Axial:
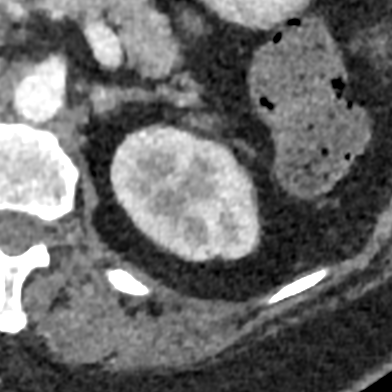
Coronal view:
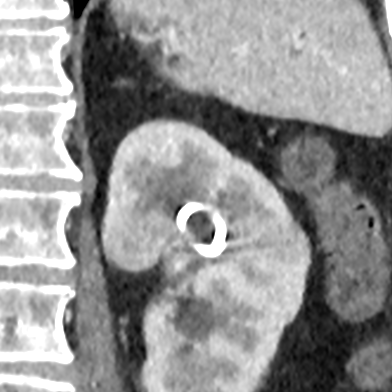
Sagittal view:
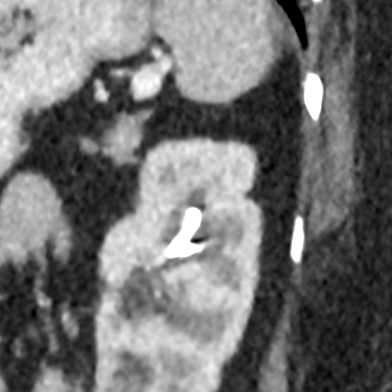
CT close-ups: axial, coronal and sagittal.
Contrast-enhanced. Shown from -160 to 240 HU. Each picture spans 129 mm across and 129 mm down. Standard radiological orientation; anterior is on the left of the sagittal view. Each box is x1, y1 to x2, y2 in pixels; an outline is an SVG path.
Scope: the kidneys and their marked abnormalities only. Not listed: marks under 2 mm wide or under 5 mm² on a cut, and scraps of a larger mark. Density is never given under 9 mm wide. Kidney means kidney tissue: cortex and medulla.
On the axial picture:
Left kidney tissue: x1=109 y1=123 x2=265 y2=263; the slice crosses its upper third.
The left kidney shows no marked lesion here.
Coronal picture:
The left renal parenchyma is at x1=98 y1=115 x2=313 y2=391 (cut off by the picture's edge).
No focal abnormality is marked in the left kidney on this image.
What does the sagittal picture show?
The left renal parenchyma is at x1=92 y1=135 x2=266 y2=391 (cut off by the picture's edge).
No lesion is recorded in the left kidney on this cut.